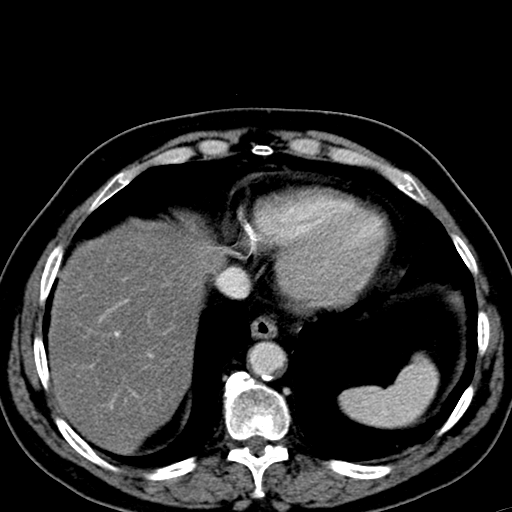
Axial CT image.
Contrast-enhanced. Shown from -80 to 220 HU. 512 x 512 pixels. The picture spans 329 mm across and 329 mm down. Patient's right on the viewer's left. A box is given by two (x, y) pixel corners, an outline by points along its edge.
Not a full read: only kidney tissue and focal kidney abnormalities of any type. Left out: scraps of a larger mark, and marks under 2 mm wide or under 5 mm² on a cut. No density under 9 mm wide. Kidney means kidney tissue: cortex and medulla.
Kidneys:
No kidney is on this slice, which lies roughly 4 cm above the level of the kidneys.